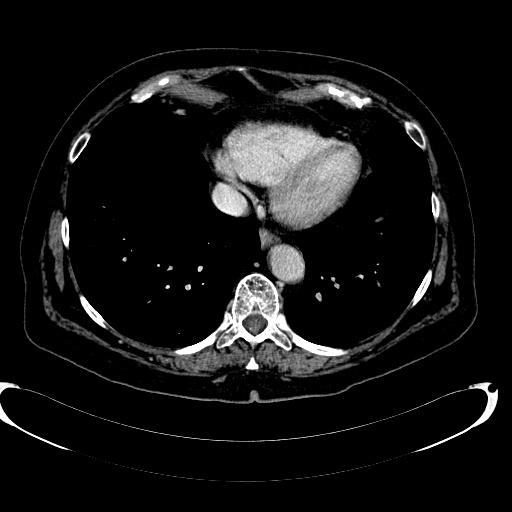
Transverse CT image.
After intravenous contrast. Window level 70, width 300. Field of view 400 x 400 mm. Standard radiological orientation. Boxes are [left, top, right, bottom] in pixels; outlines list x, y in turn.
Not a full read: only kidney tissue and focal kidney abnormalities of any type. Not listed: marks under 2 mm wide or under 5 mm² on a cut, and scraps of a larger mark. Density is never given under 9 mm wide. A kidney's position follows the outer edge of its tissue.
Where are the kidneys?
This slice is about 8 cm above the level of the kidneys and shows no kidney.
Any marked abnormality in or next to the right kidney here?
No.
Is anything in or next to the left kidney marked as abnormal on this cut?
No.